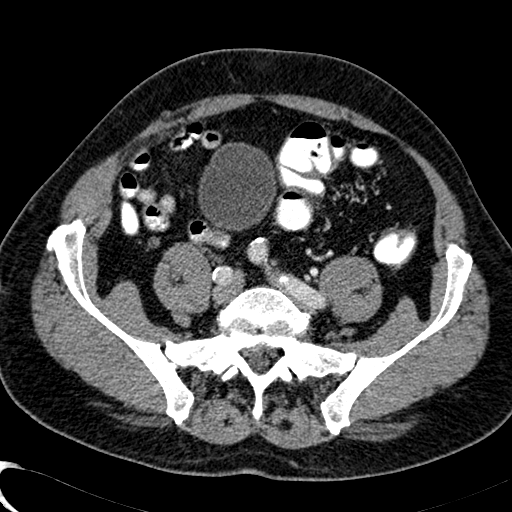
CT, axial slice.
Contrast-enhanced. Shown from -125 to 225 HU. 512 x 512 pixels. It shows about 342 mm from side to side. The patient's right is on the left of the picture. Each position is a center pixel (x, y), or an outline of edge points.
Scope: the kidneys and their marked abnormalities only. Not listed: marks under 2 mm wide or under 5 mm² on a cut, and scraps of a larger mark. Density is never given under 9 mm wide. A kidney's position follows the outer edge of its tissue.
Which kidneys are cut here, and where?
The slice lies below the level of the kidneys, by about 5 cm; no kidney tissue is cut.
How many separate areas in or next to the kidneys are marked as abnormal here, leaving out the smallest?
None.